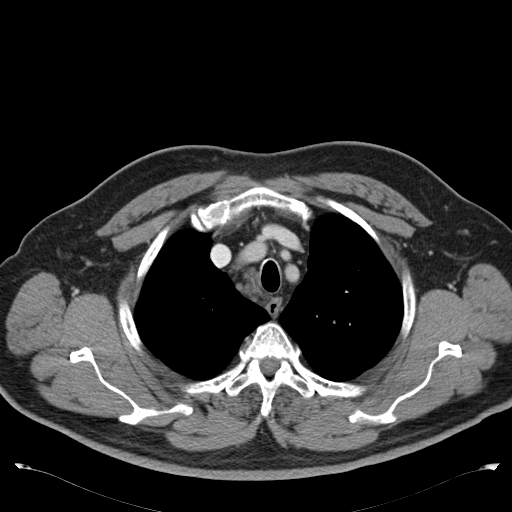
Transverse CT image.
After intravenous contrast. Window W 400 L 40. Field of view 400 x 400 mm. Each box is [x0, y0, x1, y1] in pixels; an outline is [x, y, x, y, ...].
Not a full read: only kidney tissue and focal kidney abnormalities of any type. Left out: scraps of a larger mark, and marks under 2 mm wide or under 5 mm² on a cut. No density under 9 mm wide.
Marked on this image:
No kidney is on this slice, which lies about 23 cm above the level of the kidneys.